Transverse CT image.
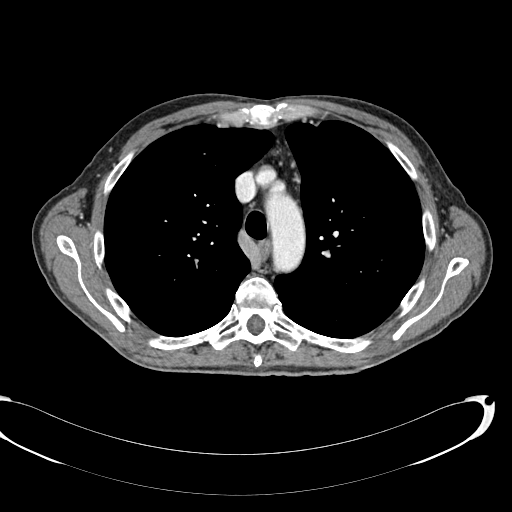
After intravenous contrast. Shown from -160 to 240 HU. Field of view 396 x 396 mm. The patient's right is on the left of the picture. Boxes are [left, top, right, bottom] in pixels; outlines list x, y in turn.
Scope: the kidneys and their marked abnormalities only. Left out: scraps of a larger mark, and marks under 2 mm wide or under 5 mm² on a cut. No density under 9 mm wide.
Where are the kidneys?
The slice lies above the level of the kidney, by about 18 cm; no kidney tissue is cut.
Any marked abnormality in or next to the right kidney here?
No.
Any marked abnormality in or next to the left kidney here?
No.